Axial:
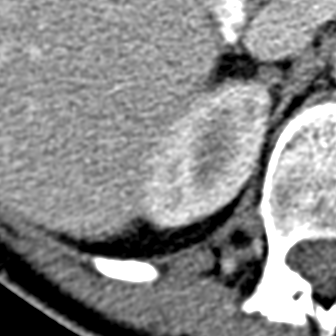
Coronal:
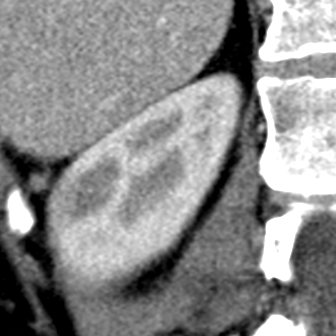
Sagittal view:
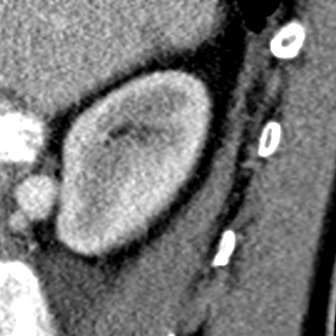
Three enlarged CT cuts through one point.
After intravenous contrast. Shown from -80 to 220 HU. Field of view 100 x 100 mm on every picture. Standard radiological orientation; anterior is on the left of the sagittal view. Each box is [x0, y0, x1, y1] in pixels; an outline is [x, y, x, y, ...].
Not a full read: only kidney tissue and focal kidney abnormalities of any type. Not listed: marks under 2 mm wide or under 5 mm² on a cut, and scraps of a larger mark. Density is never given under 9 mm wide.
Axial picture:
The right renal parenchyma is at [133, 76, 273, 233], cut through its upper pole.
No focal abnormality is marked in the right kidney on this image.
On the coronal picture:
Right kidney tissue: [44, 70, 243, 285].
No focal abnormality is recorded in the right kidney on this cut.
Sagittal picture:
The right renal parenchyma is at [56, 64, 214, 259].
The right kidney shows no marked focal abnormality here.